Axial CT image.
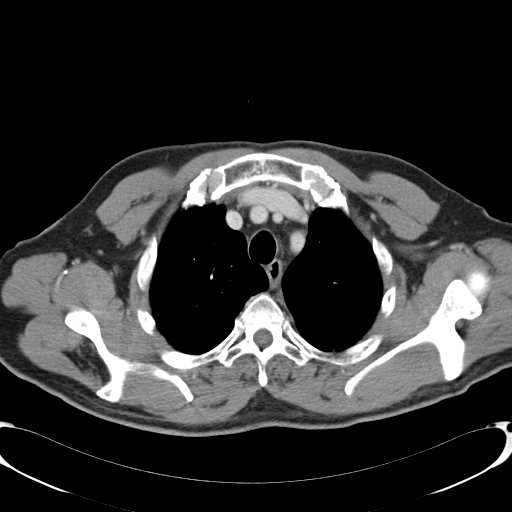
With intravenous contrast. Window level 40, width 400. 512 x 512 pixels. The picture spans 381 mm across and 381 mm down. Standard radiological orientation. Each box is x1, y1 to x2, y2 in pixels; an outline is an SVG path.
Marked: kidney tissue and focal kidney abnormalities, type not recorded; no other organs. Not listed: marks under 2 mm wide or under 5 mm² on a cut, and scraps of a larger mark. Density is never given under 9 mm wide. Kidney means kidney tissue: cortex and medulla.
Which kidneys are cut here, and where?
No kidney is on this slice, which lies about 24 cm above the level of the kidneys.
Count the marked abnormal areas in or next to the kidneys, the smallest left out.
None.